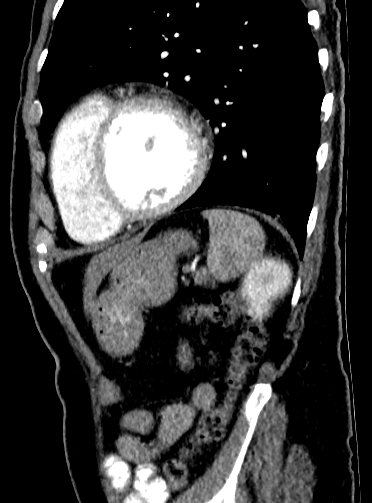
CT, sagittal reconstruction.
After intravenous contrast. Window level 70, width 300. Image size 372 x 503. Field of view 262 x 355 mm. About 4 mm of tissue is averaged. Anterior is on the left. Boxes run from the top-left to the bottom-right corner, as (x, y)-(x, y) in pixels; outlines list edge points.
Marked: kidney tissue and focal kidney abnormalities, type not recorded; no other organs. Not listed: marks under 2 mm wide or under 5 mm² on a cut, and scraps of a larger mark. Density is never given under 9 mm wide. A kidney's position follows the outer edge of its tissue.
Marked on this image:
Left kidney tissue: outline (265, 257) (277, 261) (283, 261) (291, 271) (291, 280) (290, 285) (288, 287) (288, 291) (279, 298) (275, 299) (271, 304) (268, 311) (268, 316) (265, 319) (254, 319) (250, 315) (250, 309) (247, 300) (242, 295) (242, 287) (243, 282) (254, 262).
No focal abnormality is marked in the left kidney on this image.